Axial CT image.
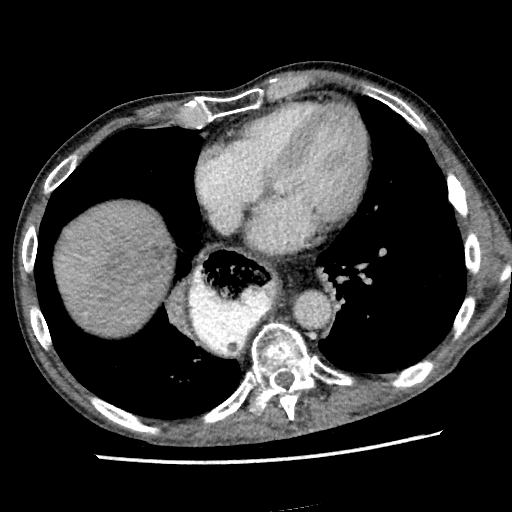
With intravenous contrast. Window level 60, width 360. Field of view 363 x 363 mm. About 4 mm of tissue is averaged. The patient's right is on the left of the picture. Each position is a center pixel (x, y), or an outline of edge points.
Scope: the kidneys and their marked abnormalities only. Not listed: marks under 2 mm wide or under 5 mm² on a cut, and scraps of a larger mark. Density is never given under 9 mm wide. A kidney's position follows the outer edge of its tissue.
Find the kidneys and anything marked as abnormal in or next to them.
The slice lies above the level of the kidneys, by roughly 4 cm; no kidney tissue is cut.